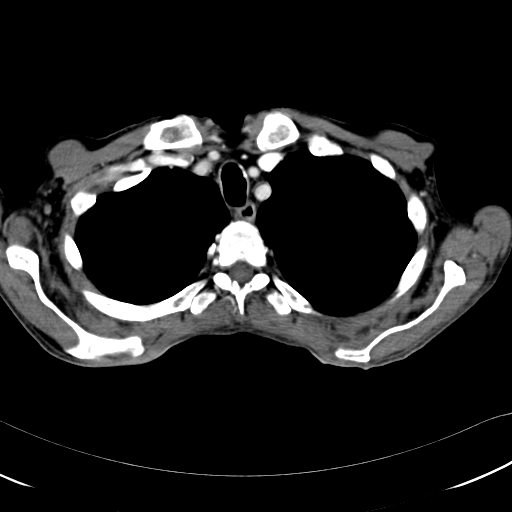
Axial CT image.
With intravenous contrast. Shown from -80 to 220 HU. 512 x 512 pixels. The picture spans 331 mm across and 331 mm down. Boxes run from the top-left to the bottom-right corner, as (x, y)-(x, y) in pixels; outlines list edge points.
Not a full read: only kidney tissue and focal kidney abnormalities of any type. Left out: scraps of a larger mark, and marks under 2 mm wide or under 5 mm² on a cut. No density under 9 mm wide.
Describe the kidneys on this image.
This slice is roughly 20 cm above the level of the kidneys and shows no kidney.